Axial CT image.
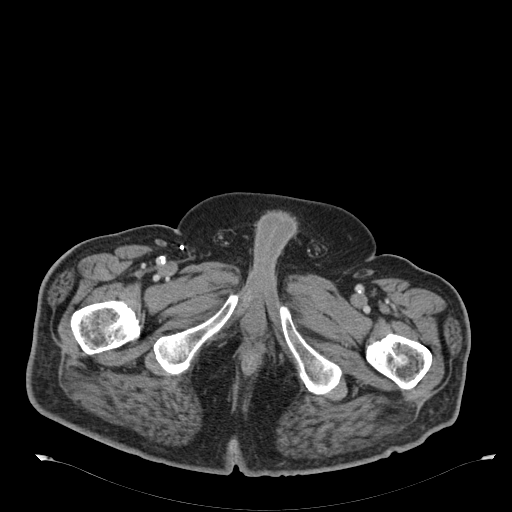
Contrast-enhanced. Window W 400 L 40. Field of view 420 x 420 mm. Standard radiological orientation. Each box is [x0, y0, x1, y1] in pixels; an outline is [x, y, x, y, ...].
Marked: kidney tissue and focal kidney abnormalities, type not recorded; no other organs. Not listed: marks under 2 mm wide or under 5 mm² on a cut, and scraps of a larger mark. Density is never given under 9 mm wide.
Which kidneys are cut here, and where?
This slice is about 25 cm below the level of the kidneys and shows no kidney.
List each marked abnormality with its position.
None.